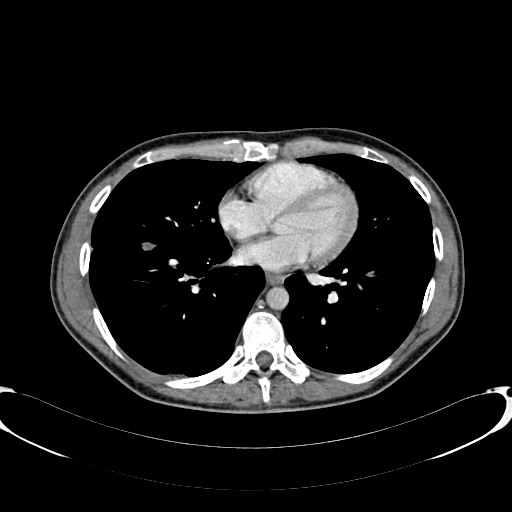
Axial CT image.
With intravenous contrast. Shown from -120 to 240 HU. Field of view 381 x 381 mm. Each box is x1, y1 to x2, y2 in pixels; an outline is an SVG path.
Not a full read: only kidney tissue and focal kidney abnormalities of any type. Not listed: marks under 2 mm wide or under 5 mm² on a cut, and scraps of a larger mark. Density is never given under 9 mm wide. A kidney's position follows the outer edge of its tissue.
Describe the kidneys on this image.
This slice is about 9 cm above the level of the kidneys and shows no kidney.